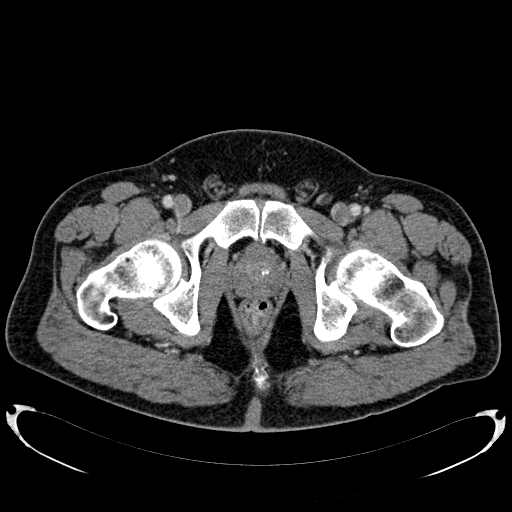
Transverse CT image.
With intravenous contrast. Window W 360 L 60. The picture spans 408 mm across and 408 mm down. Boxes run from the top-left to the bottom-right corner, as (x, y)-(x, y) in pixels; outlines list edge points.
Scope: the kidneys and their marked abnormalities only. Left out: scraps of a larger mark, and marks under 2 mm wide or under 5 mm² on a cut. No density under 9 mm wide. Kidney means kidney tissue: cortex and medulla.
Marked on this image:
No kidney is on this slice, which lies about 16 cm below the level of the kidneys.